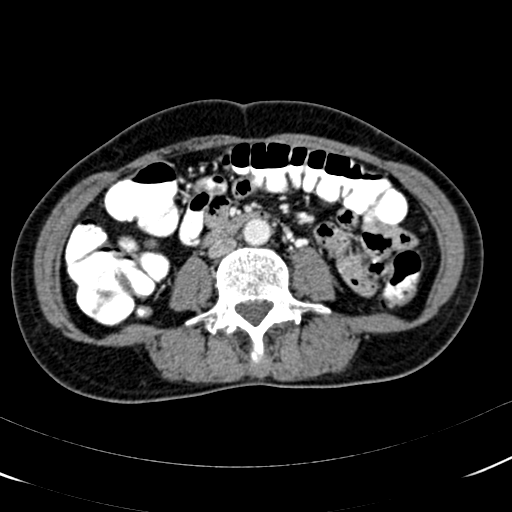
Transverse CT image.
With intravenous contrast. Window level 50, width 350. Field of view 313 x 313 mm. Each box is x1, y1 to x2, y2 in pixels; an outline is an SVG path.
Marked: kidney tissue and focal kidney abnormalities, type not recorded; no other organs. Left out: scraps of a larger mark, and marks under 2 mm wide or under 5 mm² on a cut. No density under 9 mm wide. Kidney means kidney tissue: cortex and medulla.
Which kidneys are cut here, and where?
No kidney is on this slice, which lies less than 3 cm below the level of the kidneys.
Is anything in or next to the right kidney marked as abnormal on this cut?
No.
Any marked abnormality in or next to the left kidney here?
No.